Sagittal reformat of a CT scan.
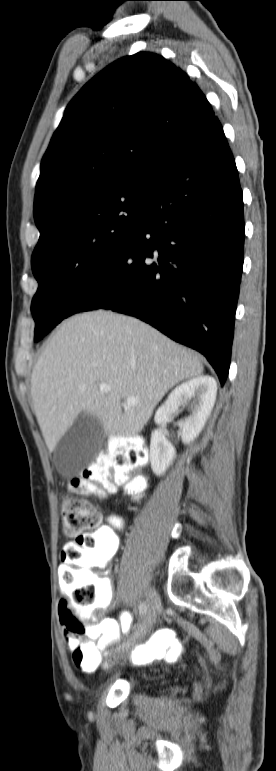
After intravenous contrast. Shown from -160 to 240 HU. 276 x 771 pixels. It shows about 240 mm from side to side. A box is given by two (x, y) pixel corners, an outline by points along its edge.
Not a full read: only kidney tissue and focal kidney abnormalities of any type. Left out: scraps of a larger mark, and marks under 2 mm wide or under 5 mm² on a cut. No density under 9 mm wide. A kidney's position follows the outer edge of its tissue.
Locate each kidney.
Right kidney tissue: in two parts, outline (153, 430) (159, 430) (162, 432) (171, 441) (173, 446) (176, 449) (176, 457) (173, 464) (167, 468) (161, 477) (155, 475) (149, 461) (150, 441) and outline (200, 375) (210, 375) (214, 377) (217, 381) (217, 397) (215, 400) (215, 407) (211, 410) (205, 422) (205, 425) (195, 439) (190, 444) (184, 444) (182, 432) (178, 426) (178, 422) (180, 419) (190, 416) (194, 413) (185, 408) (181, 413) (181, 416) (172, 416) (163, 425) (158, 425) (156, 423) (156, 412) (159, 409) (159, 407) (167, 400) (169, 394) (174, 388) (188, 379).
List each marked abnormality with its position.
The right kidney shows no marked focal lesion here.